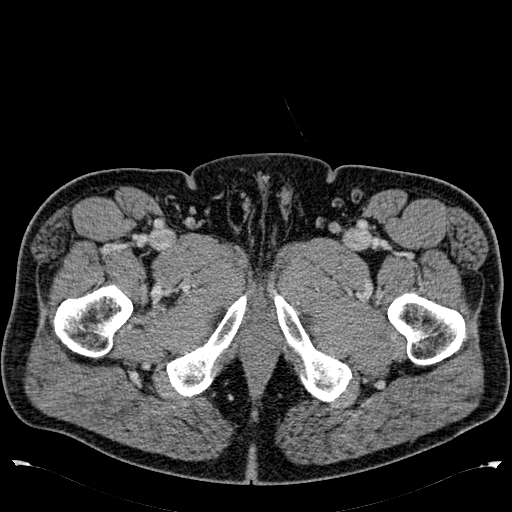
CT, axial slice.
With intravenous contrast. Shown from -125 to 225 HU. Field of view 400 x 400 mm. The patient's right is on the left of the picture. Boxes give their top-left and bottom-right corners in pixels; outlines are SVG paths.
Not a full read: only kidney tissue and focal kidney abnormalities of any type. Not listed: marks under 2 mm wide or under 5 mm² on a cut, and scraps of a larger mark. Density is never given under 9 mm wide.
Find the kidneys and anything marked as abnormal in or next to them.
The slice lies below the level of the kidneys, by roughly 22 cm; no kidney tissue is cut.